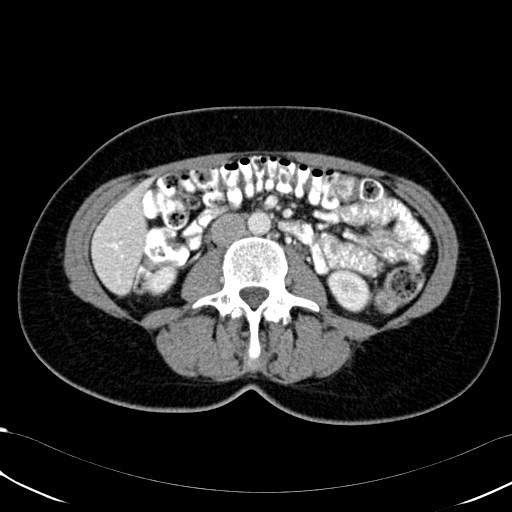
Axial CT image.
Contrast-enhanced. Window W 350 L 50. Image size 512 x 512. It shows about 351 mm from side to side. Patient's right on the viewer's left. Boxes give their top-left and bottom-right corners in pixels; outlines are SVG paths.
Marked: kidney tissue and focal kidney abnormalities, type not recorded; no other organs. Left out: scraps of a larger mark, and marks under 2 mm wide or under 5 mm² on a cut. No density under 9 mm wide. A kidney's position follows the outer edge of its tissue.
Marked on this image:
The right renal parenchyma is at x1=147 y1=264 x2=179 y2=297, cut through its lower third. Left kidney x1=326 y1=268 x2=373 y2=313; the slice crosses its lower third.
No focal abnormality is marked in either kidney on this image.